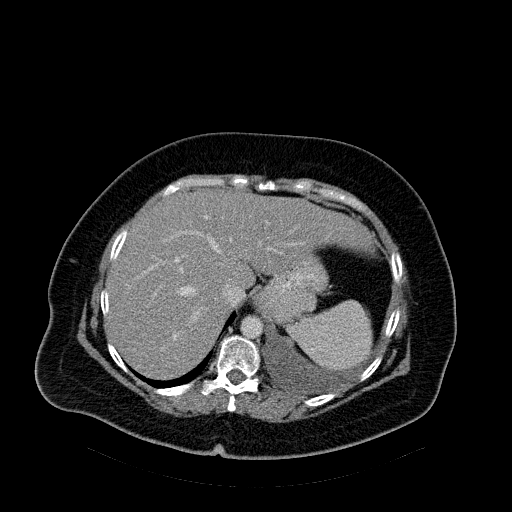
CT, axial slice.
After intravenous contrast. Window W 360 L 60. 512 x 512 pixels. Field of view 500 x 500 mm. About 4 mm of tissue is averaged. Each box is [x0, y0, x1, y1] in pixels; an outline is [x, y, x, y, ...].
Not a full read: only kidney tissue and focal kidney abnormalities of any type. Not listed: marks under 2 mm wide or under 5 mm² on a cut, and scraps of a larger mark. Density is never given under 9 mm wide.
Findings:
No kidney is on this slice, which lies about 4 cm above the level of the kidneys.